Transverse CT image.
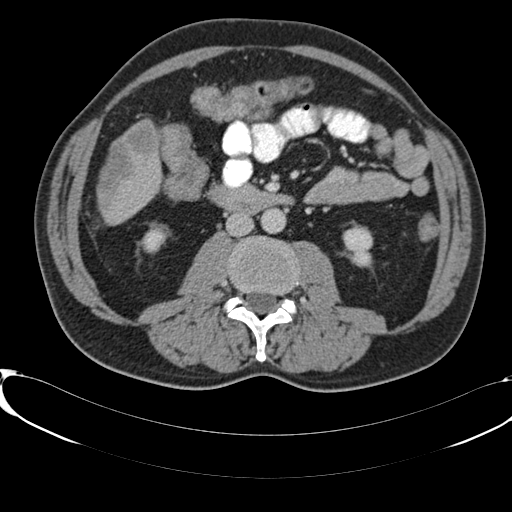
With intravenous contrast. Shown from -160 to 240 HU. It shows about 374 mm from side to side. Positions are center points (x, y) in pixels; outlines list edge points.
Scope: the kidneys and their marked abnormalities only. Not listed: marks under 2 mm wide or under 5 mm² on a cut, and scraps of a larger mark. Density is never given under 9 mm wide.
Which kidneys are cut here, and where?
Right kidney tissue: outline (157, 227) (162, 227) (166, 231) (167, 233) (166, 241) (164, 242) (164, 244) (159, 252) (156, 253) (145, 252) (144, 249) (142, 248) (142, 240) (144, 239) (145, 234) (149, 230) (156, 229); the slice crosses its lower third. Left kidney tissue: outline (352, 227) (363, 227) (364, 229) (367, 229) (370, 231) (370, 233) (372, 235) (372, 239) (374, 240) (374, 244) (372, 245) (370, 250) (372, 256) (372, 266) (371, 267) (359, 267) (353, 263) (352, 253) (345, 246) (344, 239) (342, 238) (344, 236) (345, 231) (351, 229); the slice crosses its lower third.
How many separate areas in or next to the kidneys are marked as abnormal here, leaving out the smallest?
None.
No focal abnormality is marked in either kidney on this image.